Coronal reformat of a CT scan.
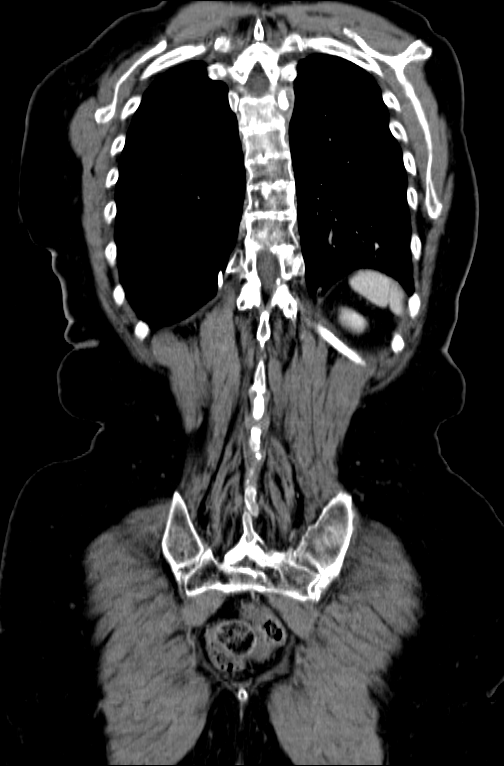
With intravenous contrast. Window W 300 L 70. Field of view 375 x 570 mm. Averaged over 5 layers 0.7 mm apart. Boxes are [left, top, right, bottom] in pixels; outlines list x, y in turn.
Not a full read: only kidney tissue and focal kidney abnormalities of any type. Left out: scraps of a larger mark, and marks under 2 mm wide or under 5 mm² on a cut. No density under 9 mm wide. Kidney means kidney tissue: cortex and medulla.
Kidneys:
No right kidney on this image. The left renal parenchyma is at [338, 306, 369, 334].
No lesion is recorded in the left kidney on this cut.